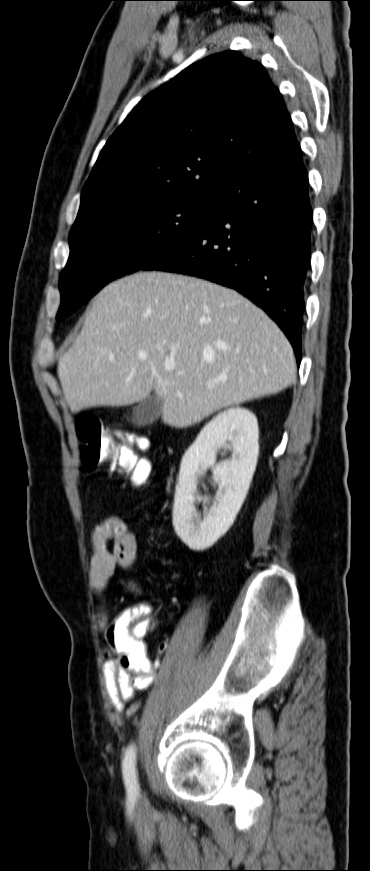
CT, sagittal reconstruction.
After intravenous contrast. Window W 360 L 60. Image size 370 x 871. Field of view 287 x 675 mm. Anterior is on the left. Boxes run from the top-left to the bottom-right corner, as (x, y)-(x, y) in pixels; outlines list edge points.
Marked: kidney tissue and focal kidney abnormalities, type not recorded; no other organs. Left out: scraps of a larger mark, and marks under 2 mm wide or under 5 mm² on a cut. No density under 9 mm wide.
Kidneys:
Right kidney (171, 405)-(261, 553).
No abnormality is recorded in the right kidney on this cut.